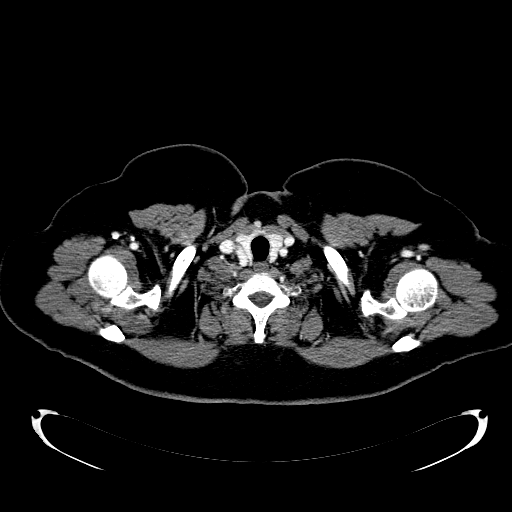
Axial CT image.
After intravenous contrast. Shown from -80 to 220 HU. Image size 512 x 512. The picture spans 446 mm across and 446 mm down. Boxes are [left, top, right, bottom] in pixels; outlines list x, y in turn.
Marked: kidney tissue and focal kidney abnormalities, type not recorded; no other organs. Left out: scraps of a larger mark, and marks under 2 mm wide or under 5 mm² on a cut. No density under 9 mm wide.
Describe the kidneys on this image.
This slice is about 27 cm above the level of the kidneys and shows no kidney.